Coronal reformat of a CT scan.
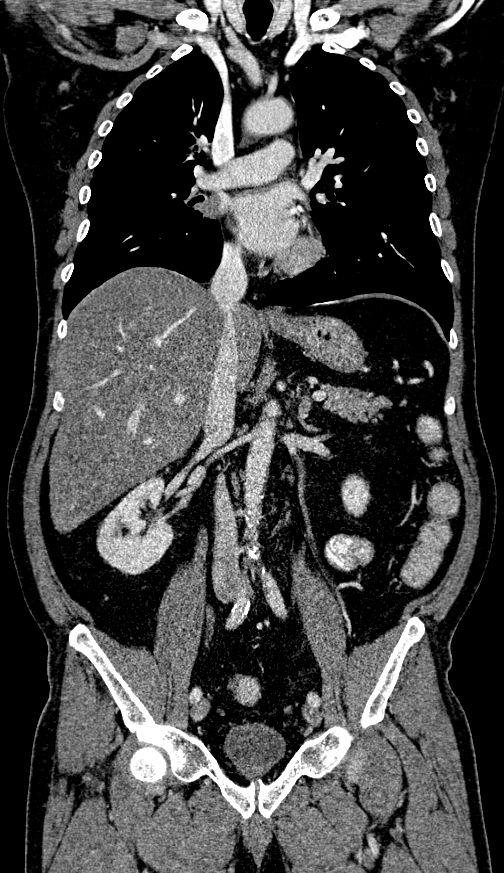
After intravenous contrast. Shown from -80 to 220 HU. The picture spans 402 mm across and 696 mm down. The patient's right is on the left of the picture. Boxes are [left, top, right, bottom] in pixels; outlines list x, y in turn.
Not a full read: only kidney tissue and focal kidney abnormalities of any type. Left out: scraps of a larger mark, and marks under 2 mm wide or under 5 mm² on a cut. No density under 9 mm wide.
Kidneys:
Right kidney tissue: [96, 475, 175, 577]. Left kidney tissue: [340, 473, 372, 518].
No focal abnormality is marked in either kidney on this image.